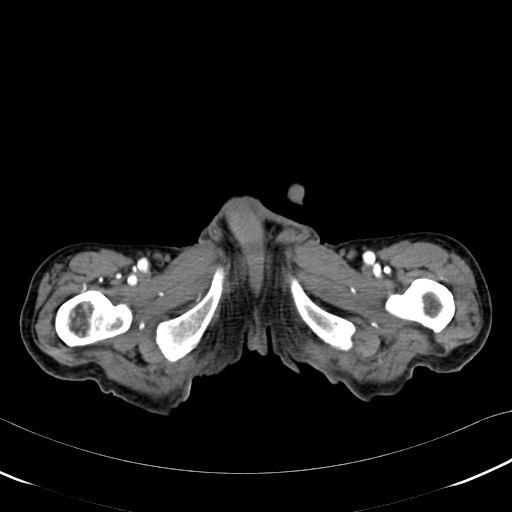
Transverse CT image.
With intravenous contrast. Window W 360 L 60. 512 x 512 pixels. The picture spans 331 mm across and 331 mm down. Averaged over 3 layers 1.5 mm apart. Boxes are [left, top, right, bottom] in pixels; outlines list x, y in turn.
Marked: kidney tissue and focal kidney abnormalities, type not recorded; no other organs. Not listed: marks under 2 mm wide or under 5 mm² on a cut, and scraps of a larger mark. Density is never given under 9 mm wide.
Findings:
The slice lies below the level of the kidneys, by roughly 25 cm; no kidney tissue is cut.